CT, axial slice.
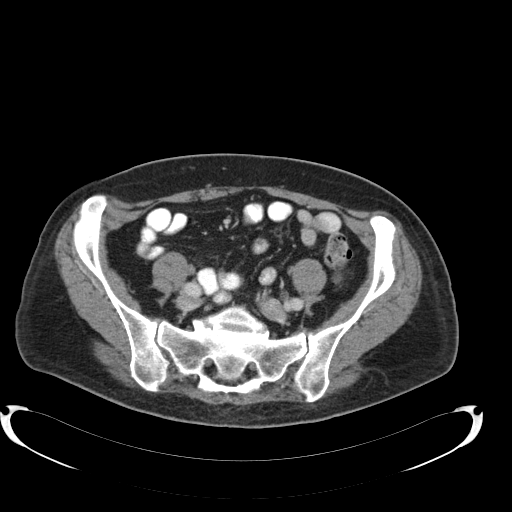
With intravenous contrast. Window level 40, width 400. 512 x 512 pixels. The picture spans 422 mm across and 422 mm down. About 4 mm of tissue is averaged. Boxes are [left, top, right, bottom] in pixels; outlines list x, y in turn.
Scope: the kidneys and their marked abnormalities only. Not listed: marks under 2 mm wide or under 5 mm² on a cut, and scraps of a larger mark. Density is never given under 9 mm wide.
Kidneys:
This slice is roughly 8 cm below the level of the kidneys and shows no kidney.